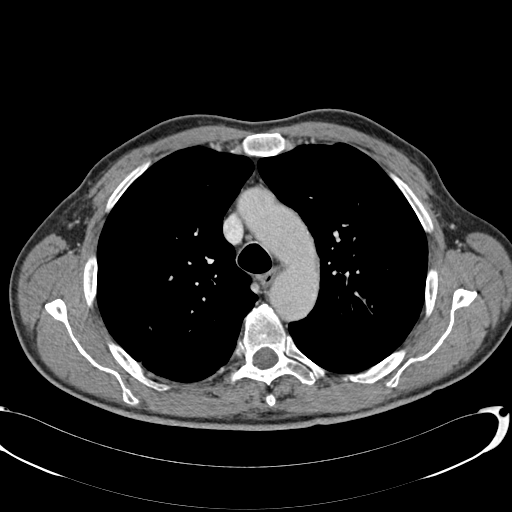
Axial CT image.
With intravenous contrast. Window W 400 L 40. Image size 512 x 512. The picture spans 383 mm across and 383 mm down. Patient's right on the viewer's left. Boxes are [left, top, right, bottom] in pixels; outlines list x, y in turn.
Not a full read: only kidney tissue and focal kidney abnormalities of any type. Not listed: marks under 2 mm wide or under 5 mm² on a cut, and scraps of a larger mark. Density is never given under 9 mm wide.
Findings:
No kidney is on this slice, which lies roughly 22 cm above the level of the kidneys.